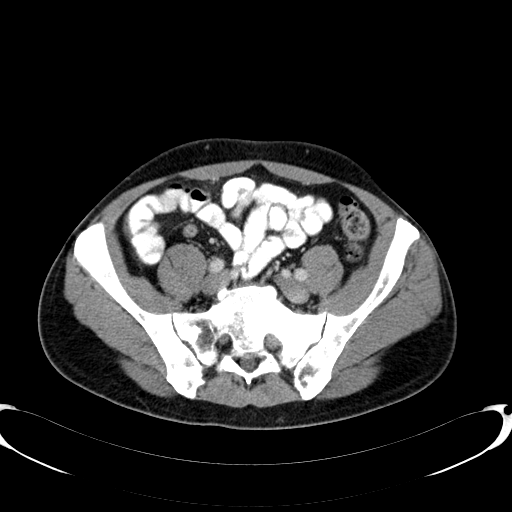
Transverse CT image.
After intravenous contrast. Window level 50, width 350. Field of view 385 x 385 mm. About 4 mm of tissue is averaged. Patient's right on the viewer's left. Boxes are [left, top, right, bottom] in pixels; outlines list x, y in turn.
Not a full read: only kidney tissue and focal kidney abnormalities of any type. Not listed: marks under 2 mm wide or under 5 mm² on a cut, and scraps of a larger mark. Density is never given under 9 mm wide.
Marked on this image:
No kidney is on this slice, which lies roughly 7 cm below the level of the kidneys.